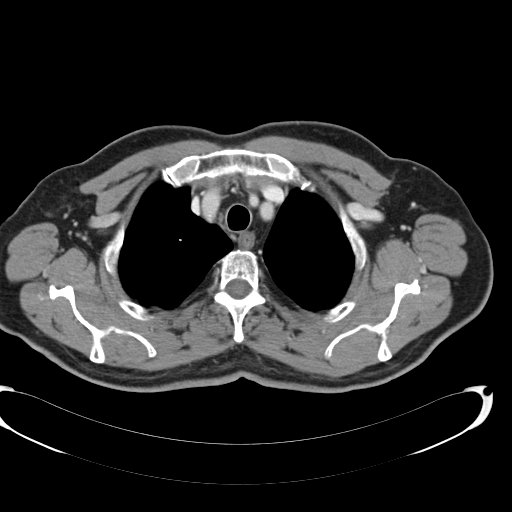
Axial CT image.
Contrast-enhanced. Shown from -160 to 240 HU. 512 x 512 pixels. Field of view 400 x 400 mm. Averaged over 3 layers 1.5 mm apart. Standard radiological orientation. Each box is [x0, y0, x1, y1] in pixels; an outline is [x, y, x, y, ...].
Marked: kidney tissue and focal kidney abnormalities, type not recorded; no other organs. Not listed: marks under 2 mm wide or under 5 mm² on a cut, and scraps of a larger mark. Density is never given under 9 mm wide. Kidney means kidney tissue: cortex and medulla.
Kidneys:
This slice is roughly 26 cm above the level of the kidney and shows no kidney.